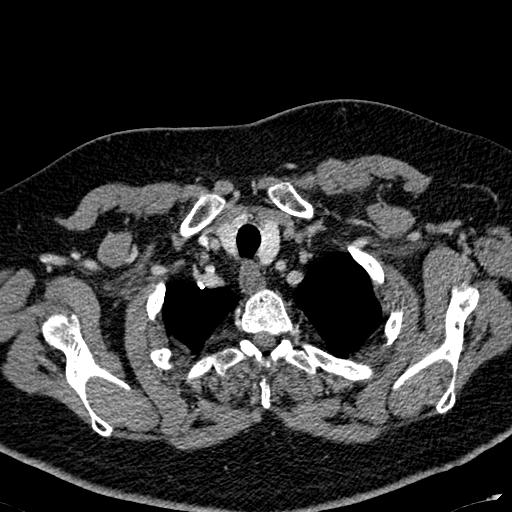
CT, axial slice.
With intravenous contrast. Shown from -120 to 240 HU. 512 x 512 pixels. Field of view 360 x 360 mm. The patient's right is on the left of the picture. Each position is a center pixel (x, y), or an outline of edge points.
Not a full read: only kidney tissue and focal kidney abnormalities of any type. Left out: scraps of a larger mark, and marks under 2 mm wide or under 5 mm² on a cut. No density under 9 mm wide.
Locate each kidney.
No kidney is on this slice, which lies about 25 cm above the level of the kidneys.
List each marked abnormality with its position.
None.